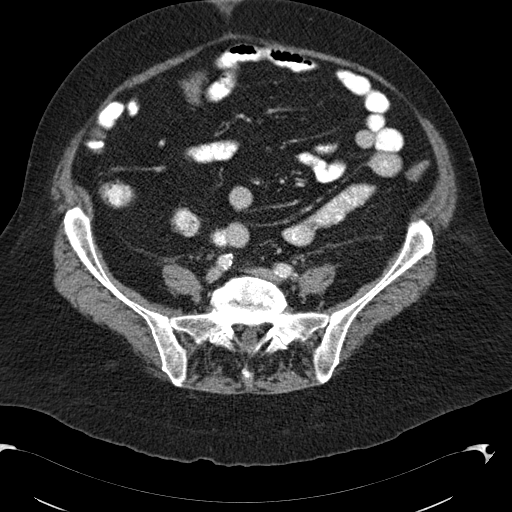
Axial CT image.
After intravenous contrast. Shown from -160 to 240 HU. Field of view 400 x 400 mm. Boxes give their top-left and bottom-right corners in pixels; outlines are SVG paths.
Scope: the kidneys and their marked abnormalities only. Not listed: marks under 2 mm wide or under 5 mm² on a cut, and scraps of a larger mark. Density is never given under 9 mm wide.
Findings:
This slice is about 5 cm below the level of the kidneys and shows no kidney.